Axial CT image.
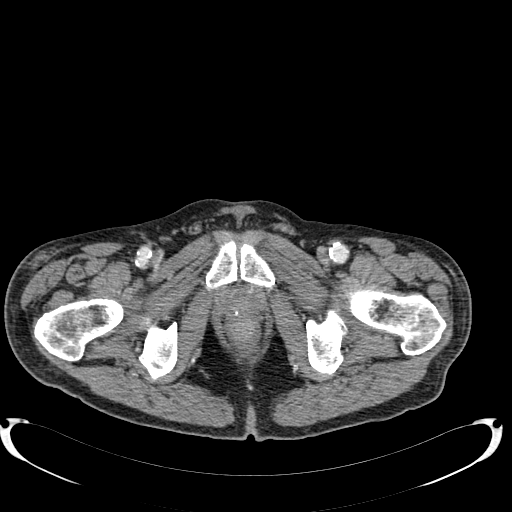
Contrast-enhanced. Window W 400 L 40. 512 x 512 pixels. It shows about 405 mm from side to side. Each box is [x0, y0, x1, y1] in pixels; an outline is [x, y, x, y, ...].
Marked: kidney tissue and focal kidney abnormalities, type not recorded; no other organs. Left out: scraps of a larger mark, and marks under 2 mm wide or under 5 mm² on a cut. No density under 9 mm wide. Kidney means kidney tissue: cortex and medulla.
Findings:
This slice is about 18 cm below the level of the kidney and shows no kidney.